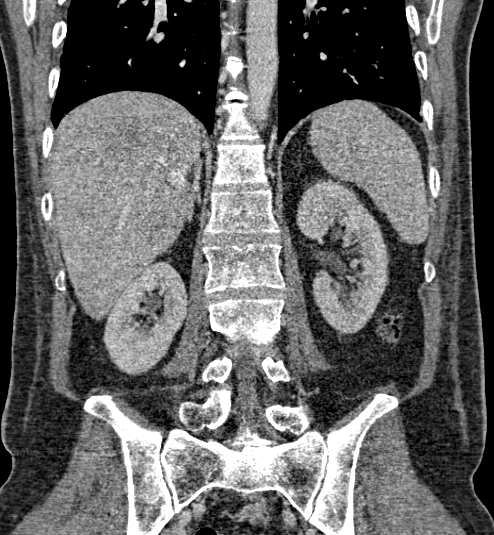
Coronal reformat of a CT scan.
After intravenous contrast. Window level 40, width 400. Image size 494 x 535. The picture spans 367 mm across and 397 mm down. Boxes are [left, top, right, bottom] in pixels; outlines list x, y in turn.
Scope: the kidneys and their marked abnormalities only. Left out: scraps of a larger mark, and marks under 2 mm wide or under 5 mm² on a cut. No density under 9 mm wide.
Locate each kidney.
The right renal parenchyma is at [102, 262, 189, 376]. The left renal parenchyma is at [295, 179, 390, 336].
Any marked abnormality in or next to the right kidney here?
No. The right kidney shows no marked lesion here.
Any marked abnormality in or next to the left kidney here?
No. No focal abnormality is marked in the left kidney on this image.